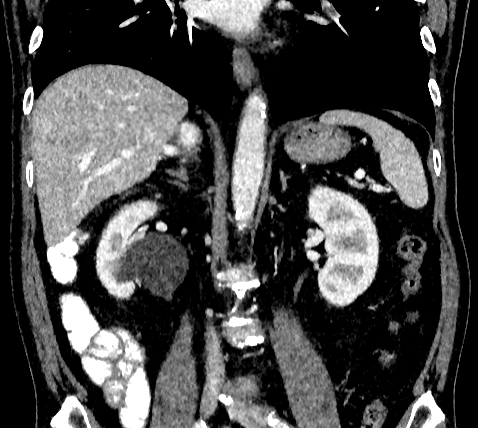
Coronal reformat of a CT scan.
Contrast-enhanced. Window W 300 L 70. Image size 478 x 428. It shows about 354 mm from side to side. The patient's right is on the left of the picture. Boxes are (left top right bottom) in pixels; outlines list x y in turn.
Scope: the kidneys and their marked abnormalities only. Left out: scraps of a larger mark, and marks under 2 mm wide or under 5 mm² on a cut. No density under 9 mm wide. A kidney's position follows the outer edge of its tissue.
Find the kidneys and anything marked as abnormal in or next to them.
Right kidney (94 198 159 303). Left kidney (306 184 381 309).
No focal abnormality is marked in either kidney on this image.